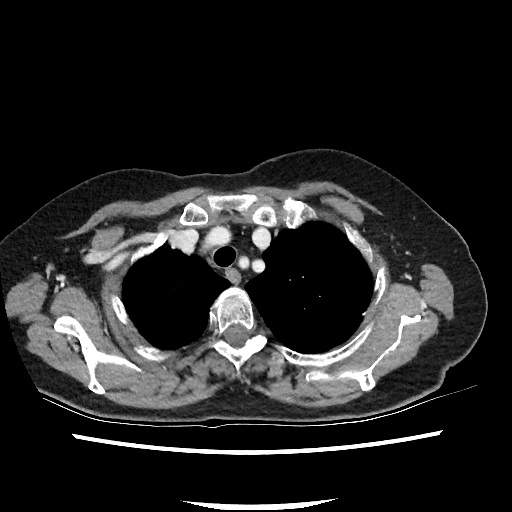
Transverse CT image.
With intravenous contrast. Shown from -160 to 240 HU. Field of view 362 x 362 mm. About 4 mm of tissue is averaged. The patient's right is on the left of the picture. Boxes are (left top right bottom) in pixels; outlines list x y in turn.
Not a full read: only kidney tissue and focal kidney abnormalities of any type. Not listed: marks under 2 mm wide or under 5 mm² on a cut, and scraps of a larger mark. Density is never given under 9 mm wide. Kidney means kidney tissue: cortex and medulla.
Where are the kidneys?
No kidney is on this slice, which lies about 23 cm above the level of the kidneys.
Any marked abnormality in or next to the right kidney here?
No.
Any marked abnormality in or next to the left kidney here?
No.